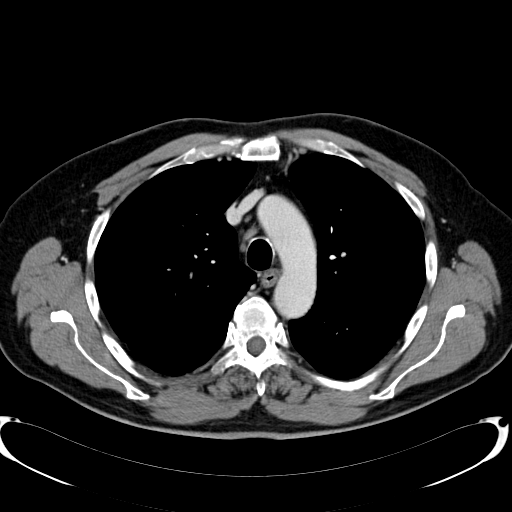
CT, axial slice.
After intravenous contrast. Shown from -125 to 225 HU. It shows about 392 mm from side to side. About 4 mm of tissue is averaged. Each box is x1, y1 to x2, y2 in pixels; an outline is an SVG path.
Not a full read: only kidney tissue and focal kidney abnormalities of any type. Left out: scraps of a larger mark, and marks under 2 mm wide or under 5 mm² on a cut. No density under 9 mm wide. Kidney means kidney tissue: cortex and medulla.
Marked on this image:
No kidney is on this slice, which lies about 19 cm above the level of the kidneys.